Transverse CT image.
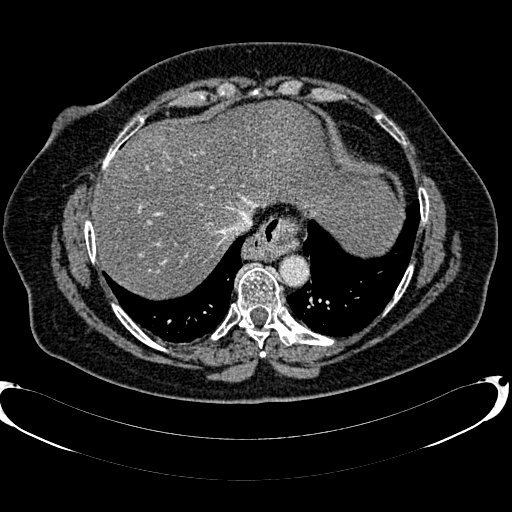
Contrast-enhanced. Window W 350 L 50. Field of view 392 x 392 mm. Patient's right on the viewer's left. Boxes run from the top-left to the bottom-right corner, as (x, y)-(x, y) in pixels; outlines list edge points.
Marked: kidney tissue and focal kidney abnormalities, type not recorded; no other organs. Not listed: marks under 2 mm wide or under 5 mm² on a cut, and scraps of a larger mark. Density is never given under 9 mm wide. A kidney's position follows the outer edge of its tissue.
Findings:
No kidney is on this slice, which lies about 6 cm above the level of the kidneys.